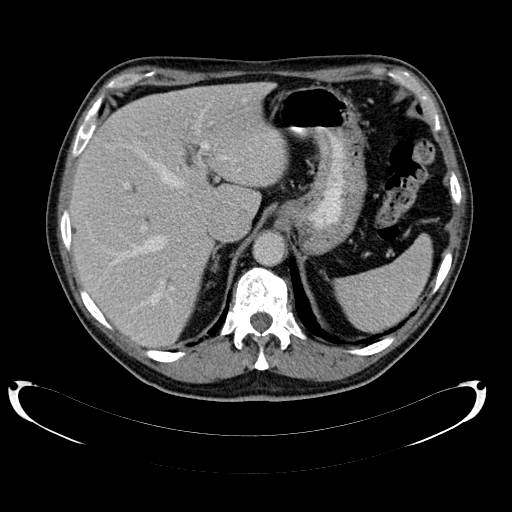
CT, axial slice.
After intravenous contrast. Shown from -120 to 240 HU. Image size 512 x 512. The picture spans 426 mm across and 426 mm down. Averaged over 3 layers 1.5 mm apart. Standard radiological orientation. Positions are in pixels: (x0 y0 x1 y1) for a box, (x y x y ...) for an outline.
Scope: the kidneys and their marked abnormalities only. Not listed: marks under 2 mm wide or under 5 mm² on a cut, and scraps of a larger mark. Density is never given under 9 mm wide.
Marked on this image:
No kidney is on this slice, which lies less than 3 cm above the level of the kidneys.